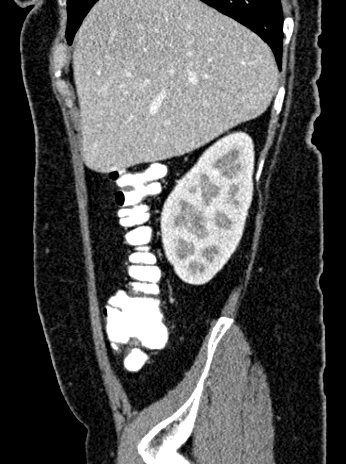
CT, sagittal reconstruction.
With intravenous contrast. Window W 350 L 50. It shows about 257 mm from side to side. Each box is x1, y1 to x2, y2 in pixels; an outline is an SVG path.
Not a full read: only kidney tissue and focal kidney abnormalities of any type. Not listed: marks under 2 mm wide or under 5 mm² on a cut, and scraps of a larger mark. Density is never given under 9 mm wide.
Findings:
The right renal parenchyma is at x1=159 y1=130 x2=257 y2=287.
The right kidney shows no marked abnormality here.